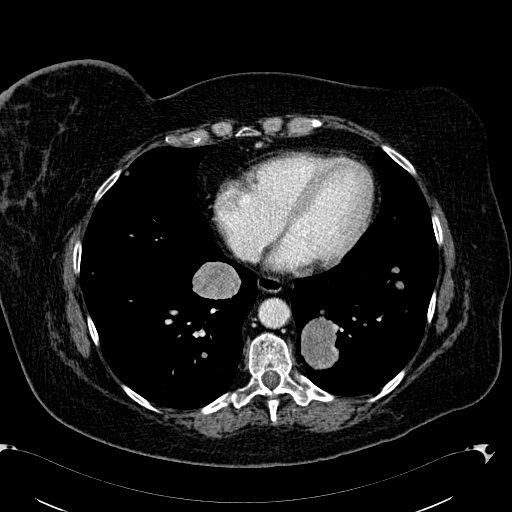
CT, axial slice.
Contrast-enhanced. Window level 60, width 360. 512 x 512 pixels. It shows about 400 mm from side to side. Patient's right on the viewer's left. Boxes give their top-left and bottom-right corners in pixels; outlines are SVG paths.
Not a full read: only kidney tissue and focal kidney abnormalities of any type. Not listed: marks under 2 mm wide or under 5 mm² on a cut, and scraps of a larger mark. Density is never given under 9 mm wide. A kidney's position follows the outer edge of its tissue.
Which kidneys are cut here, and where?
This slice is about 6 cm above the level of the kidneys and shows no kidney.
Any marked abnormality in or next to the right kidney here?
No.
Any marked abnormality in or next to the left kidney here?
No.